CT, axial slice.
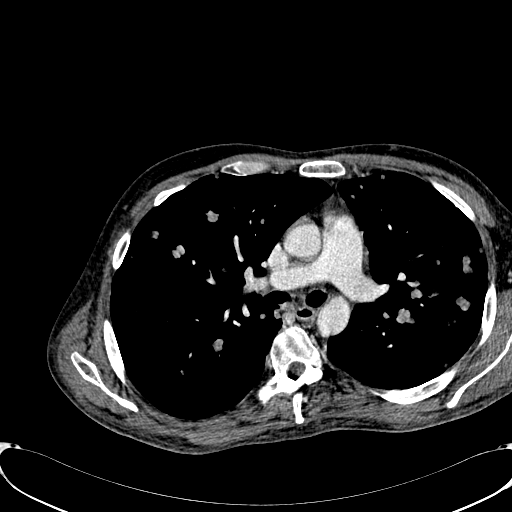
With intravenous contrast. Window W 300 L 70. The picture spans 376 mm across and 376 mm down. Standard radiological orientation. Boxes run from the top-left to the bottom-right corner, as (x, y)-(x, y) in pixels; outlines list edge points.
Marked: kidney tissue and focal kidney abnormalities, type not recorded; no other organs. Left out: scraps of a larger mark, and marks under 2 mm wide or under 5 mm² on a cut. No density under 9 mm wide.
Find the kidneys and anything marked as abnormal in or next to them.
The slice lies above the level of the kidneys, by roughly 16 cm; no kidney tissue is cut.